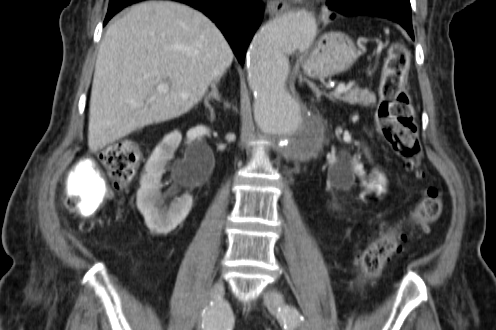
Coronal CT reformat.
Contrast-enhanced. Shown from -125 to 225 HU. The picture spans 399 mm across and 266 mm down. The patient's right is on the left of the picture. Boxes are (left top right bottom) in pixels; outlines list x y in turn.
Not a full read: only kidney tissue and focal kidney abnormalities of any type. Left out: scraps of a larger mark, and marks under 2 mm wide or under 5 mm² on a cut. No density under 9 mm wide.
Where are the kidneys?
Right kidney tissue: outline (174 130 178 131 181 136 173 156 164 169 160 192 165 204 168 204 173 200 175 196 184 193 189 193 191 195 192 201 188 216 185 218 183 223 168 235 162 235 160 233 152 233 150 231 145 223 143 215 138 209 137 197 144 169 150 155 162 139). Only the very edge of the left kidney is cut.
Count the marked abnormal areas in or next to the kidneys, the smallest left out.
One.
Focal abnormality of the right kidney, 5 x 3 mm, at (161 143 169 149).